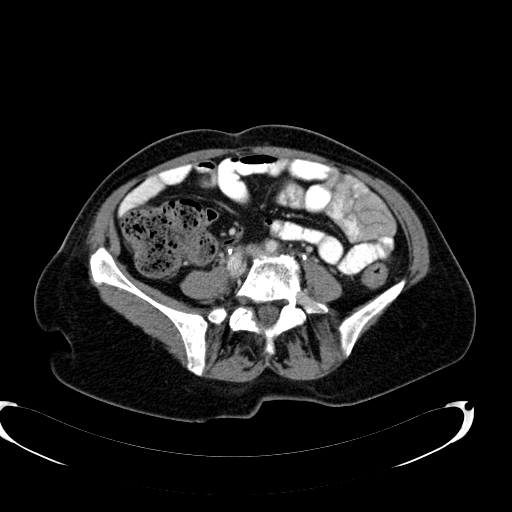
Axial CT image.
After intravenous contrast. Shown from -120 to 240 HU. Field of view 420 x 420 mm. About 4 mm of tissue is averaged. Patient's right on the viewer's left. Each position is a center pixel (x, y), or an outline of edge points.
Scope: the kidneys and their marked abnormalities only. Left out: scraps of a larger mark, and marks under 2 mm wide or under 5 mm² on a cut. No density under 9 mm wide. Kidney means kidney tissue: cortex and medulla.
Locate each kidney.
This slice is roughly 5 cm below the level of the kidneys and shows no kidney.
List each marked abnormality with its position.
None.